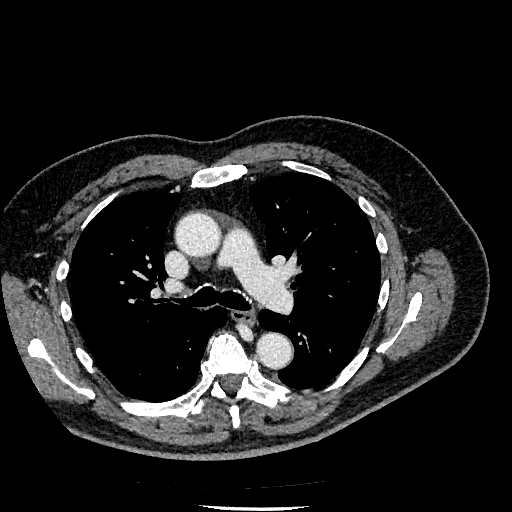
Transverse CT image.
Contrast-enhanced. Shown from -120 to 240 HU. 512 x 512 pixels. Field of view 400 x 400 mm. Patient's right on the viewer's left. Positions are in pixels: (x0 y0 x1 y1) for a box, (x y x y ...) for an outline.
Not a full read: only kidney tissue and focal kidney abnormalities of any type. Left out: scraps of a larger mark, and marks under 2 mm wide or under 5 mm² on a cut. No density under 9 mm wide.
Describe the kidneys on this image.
This slice is roughly 14 cm above the level of the kidney and shows no kidney.